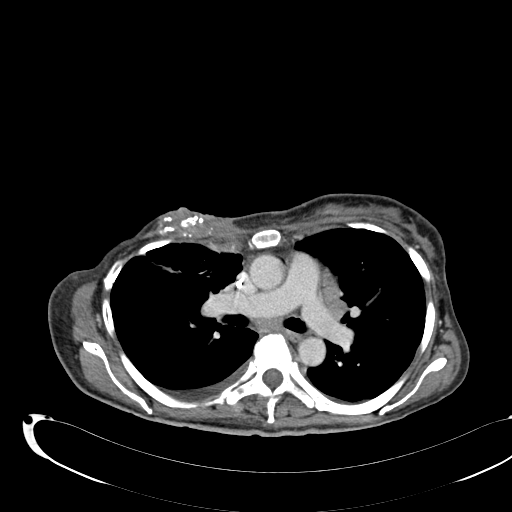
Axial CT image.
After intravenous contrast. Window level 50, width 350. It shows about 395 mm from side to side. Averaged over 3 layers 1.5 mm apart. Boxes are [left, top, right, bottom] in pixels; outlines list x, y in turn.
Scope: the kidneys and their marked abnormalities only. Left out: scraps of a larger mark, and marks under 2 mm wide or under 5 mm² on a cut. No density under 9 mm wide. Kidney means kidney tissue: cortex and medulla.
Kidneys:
No kidney is on this slice, which lies roughly 12 cm above the level of the kidneys.